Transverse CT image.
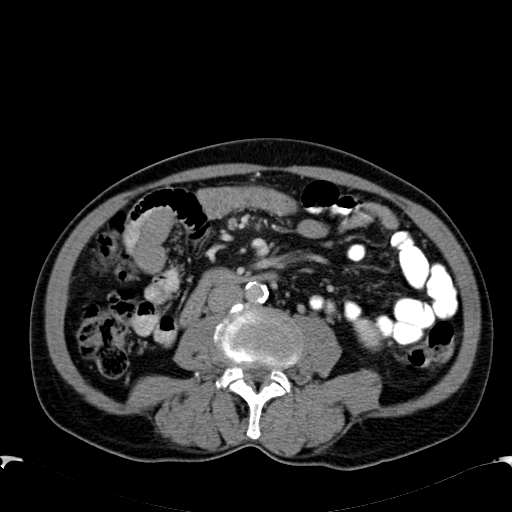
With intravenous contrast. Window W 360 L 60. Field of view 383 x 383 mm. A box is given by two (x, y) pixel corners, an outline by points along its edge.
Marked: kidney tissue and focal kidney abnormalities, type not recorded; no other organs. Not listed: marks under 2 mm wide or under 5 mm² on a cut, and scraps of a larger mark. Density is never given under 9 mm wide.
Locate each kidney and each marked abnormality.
No right kidney on this image. Left kidney tissue: outline (359, 321) (370, 321) (373, 324) (380, 338) (380, 346) (373, 348) (366, 348) (365, 347) (363, 342) (360, 339) (357, 331) (357, 323), cut through its lower pole.
No focal lesion is recorded in the left kidney on this cut.